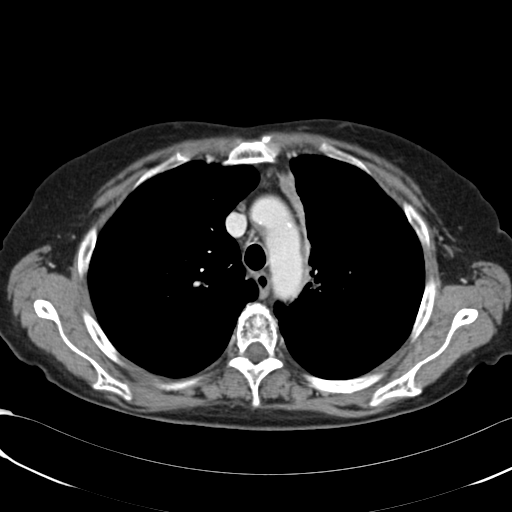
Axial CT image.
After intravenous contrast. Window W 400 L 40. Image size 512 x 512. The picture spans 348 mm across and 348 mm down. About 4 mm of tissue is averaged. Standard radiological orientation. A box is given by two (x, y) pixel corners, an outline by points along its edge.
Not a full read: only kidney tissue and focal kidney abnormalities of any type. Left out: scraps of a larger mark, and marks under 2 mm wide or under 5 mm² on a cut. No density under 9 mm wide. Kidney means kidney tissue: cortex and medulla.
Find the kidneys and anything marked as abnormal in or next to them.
This slice is roughly 20 cm above the level of the kidneys and shows no kidney.